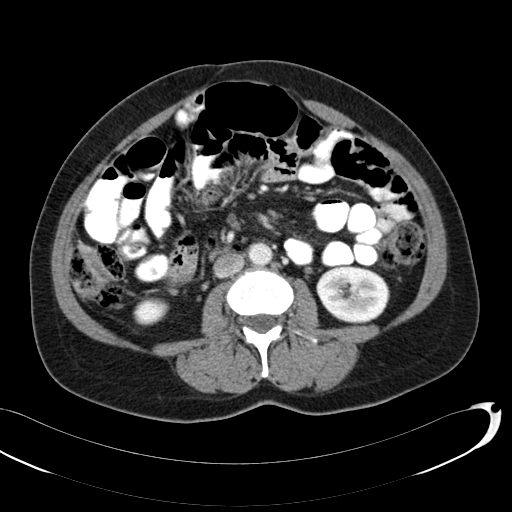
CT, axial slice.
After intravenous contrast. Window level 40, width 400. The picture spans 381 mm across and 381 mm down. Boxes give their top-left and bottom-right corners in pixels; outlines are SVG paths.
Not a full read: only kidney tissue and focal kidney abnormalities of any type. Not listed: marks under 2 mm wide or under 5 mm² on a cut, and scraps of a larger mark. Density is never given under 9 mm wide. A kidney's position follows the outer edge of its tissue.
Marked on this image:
Right kidney x1=134 y1=298 x2=169 y2=326, cut through its lower pole. Left kidney x1=315 y1=264 x2=390 y2=325, at the level of its lower pole.
No focal abnormality is marked in either kidney on this image.